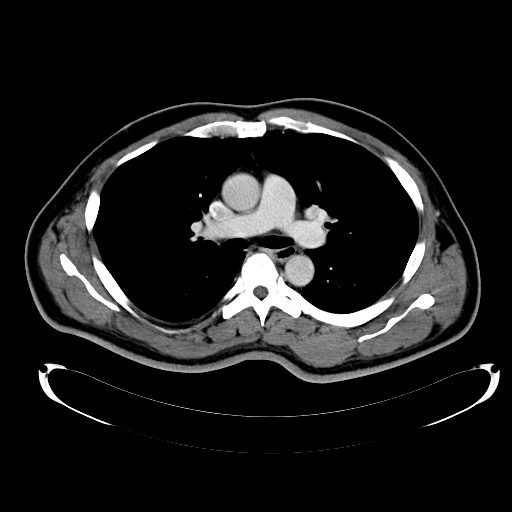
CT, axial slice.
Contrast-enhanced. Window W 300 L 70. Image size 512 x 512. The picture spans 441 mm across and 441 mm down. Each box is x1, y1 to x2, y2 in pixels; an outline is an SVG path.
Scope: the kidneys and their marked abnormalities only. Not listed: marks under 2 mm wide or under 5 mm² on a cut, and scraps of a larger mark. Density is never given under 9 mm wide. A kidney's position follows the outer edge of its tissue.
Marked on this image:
No kidney is on this slice, which lies roughly 14 cm above the level of the kidneys.